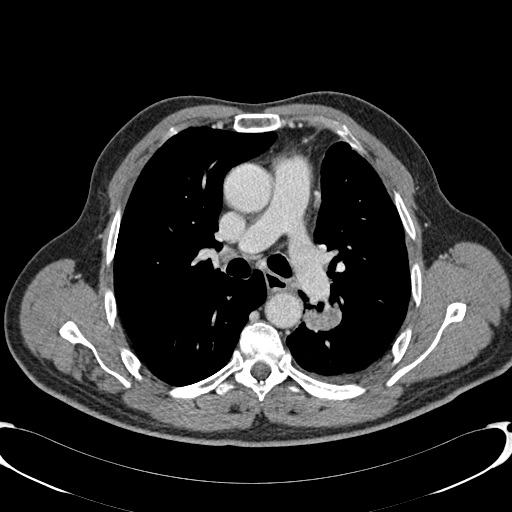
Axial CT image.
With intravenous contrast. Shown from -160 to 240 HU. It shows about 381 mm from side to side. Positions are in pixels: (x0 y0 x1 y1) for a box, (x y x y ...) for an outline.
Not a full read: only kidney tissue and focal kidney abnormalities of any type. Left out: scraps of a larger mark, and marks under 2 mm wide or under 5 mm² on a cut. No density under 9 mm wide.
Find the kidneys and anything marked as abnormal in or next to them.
No kidney is on this slice, which lies about 17 cm above the level of the kidneys.